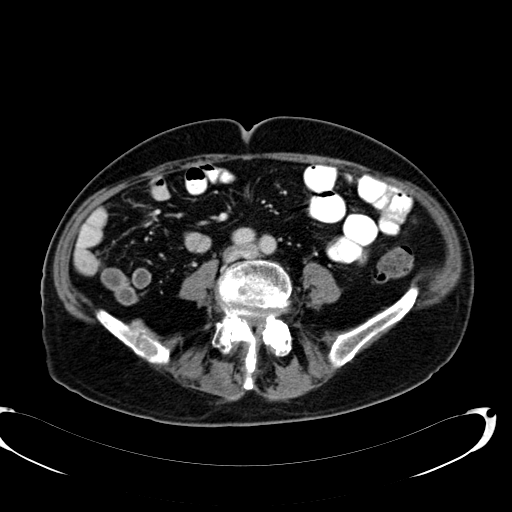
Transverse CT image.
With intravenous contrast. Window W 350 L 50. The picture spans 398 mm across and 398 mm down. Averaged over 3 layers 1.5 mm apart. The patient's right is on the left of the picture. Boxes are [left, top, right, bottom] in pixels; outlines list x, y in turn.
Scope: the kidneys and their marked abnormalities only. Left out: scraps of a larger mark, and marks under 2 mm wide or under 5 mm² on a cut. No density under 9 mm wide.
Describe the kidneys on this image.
No kidney is on this slice, which lies roughly 4 cm below the level of the kidneys.